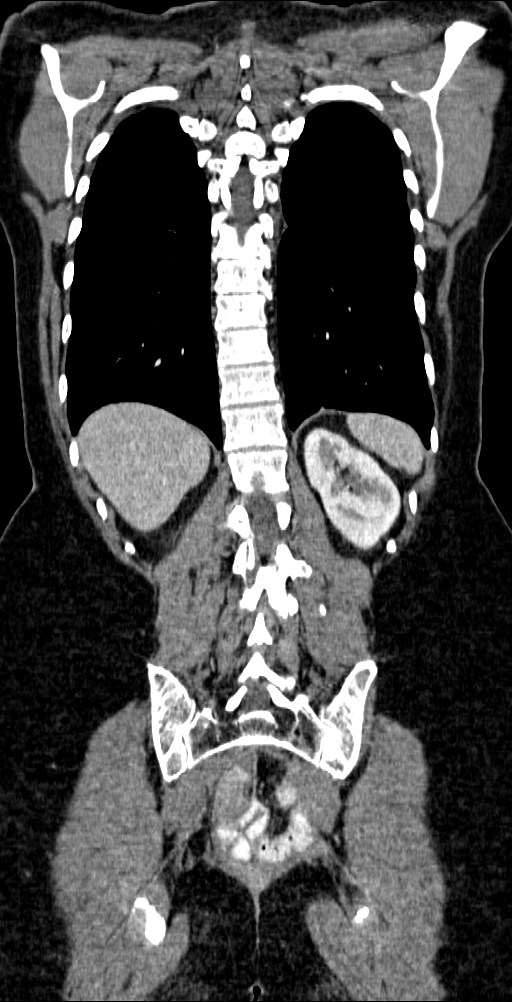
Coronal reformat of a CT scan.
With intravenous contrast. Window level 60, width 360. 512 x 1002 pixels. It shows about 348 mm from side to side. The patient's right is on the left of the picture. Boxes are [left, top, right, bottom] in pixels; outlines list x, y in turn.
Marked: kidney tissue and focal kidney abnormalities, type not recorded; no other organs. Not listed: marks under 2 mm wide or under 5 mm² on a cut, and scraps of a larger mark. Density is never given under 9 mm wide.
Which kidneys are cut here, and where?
No right kidney on this image. Left kidney tissue: outline [315, 428, 324, 428, 337, 435, 340, 435, 342, 439, 346, 440, 345, 442, 347, 444, 350, 446, 354, 446, 363, 454, 370, 457, 390, 477, 395, 487, 399, 491, 400, 508, 396, 519, 393, 525, 372, 547, 357, 547, 353, 545, 333, 525, 325, 511, 323, 500, 320, 493, 317, 490, 315, 490, 310, 483, 308, 473, 306, 470, 307, 458, 304, 444, 308, 435].
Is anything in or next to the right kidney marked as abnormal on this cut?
No.
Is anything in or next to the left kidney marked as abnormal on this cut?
No. No focal abnormality is marked in the left kidney on this image.